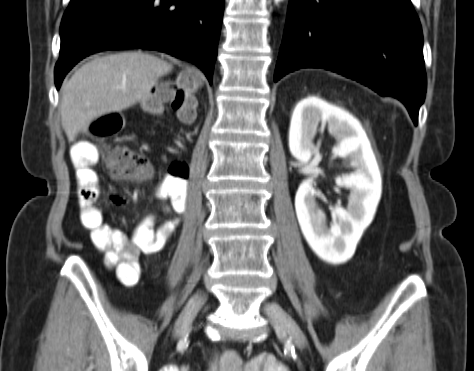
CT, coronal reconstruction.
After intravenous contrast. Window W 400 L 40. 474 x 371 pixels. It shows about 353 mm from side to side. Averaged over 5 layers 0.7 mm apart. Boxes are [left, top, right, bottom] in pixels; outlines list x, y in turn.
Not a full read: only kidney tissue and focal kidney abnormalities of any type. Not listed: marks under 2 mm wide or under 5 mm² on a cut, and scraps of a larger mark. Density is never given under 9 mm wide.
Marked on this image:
The right renal fossa holds no kidney. Left kidney tissue: [287, 93, 384, 266].
No focal lesion is recorded in the left kidney on this cut.